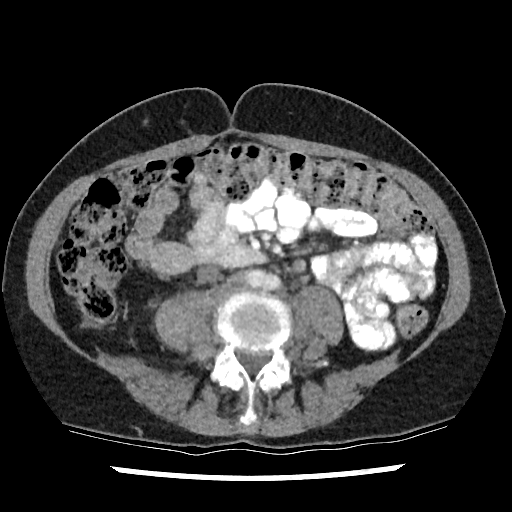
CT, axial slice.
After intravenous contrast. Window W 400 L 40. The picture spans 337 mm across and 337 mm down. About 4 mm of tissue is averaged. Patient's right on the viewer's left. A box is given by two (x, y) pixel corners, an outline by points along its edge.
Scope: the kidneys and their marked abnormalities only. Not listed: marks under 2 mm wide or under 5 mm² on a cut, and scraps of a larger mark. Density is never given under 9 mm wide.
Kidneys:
This slice is less than 3 cm below the level of the kidneys and shows no kidney.